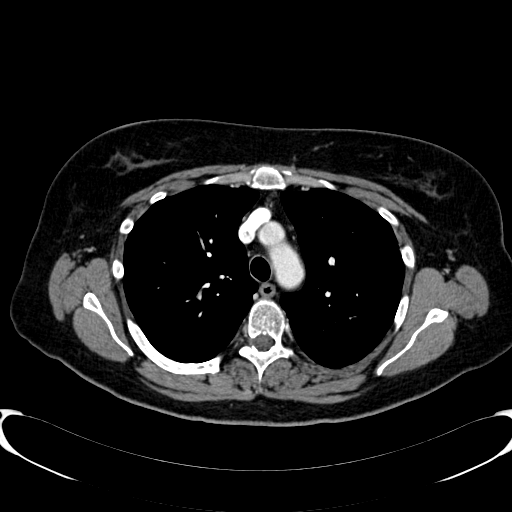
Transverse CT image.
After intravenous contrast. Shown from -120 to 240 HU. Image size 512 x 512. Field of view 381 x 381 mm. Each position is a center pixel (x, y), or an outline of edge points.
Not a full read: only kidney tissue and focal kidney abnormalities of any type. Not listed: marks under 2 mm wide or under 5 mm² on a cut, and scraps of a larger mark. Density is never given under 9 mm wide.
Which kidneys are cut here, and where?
This slice is roughly 21 cm above the level of the kidneys and shows no kidney.
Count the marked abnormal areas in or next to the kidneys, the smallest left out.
None.